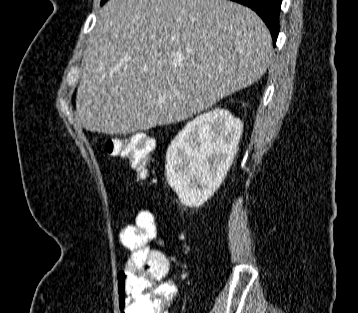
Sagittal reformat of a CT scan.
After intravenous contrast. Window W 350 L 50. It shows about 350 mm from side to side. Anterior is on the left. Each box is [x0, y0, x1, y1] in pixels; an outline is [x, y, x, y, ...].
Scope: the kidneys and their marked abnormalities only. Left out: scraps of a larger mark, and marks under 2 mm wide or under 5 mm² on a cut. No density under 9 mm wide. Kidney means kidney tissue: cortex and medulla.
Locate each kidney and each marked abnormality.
Right kidney [163, 109, 244, 208].
No lesion is recorded in the right kidney on this cut.